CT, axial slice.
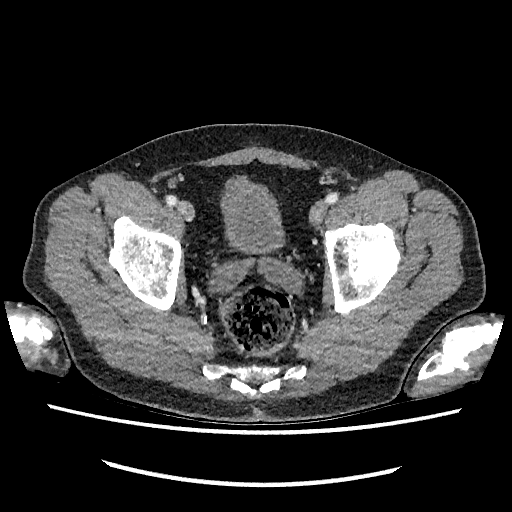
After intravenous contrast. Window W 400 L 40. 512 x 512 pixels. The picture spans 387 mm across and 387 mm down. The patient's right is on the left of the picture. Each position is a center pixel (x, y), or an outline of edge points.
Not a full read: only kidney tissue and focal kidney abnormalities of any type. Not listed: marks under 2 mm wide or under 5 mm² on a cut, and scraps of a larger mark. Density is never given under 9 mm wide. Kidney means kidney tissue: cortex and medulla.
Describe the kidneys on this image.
This slice is roughly 15 cm below the level of the kidney and shows no kidney.